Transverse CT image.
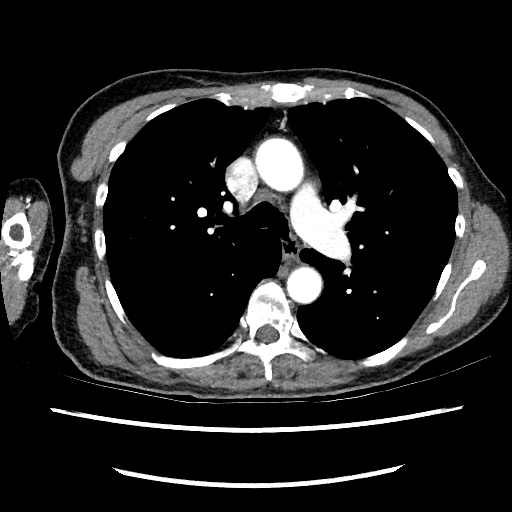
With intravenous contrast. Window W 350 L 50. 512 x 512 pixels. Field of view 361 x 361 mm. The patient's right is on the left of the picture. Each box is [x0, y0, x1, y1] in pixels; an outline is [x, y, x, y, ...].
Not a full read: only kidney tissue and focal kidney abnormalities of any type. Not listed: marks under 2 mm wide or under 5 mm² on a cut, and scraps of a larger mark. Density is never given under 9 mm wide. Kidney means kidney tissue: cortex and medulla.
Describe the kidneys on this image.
No kidney is on this slice, which lies about 13 cm above the level of the kidneys.